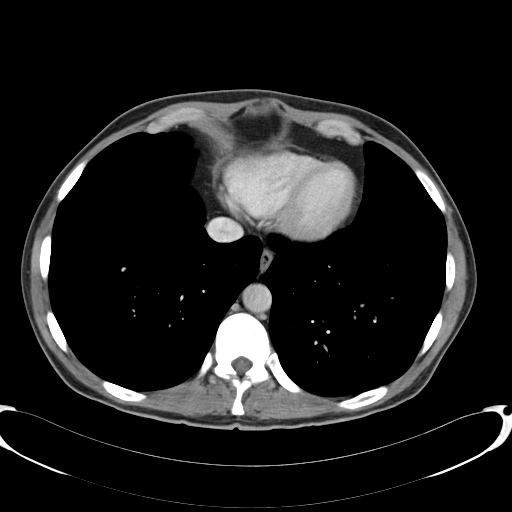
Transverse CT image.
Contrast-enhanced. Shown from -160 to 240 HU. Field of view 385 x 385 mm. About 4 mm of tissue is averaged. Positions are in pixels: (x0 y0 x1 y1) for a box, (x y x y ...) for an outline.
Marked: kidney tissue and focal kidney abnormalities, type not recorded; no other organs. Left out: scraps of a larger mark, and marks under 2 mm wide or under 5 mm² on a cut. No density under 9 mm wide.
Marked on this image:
No kidney is on this slice, which lies roughly 7 cm above the level of the kidneys.